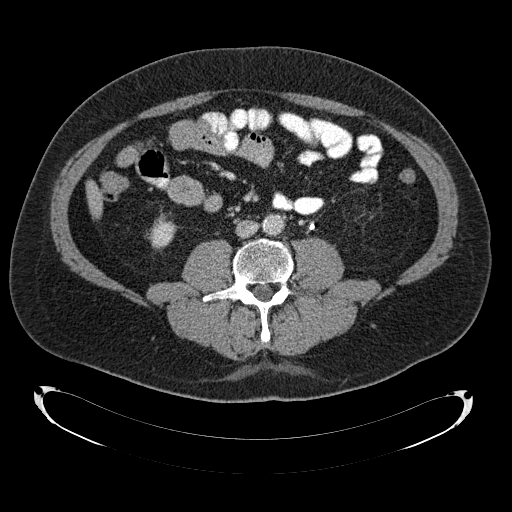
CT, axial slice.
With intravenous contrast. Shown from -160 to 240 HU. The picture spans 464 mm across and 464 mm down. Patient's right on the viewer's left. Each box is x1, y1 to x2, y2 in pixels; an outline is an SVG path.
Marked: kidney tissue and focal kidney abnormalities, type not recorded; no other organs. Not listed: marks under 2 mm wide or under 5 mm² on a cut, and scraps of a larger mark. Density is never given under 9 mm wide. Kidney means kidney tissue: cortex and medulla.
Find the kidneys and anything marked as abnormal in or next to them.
Right kidney tissue: outline M164 221L171 223L173 226V238L165 247L159 248L153 243L152 236L156 226Z, cut through its lower pole. This cut lies at the very end of the left kidney.
The right kidney shows no marked abnormality here.